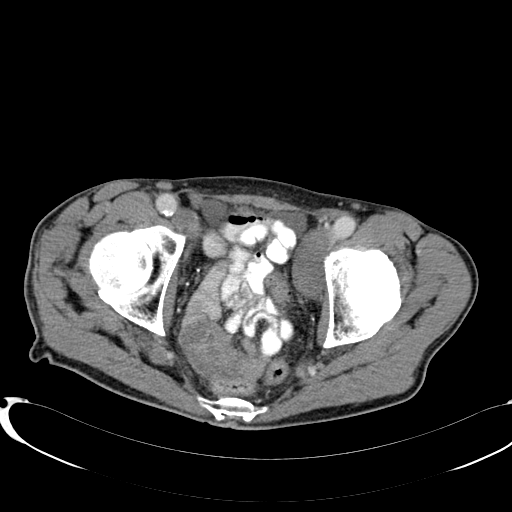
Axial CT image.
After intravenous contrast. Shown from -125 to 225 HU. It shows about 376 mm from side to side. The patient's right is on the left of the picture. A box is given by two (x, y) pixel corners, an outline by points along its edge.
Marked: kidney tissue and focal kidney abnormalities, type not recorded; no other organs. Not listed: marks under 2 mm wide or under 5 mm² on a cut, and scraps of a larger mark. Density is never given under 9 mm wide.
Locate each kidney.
This slice is about 17 cm below the level of the kidneys and shows no kidney.
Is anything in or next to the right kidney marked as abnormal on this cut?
No.
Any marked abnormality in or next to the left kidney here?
No.